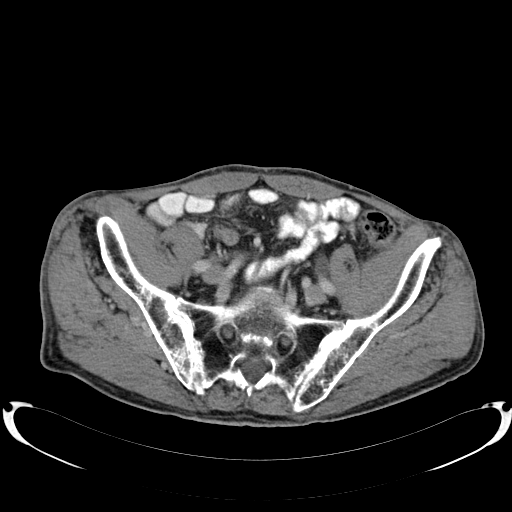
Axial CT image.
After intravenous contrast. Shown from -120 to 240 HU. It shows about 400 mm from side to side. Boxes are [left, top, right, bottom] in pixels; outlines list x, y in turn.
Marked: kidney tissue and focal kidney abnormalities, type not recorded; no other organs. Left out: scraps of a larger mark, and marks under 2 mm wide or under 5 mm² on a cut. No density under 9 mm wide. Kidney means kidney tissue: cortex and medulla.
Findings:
No kidney is on this slice, which lies about 7 cm below the level of the kidneys.